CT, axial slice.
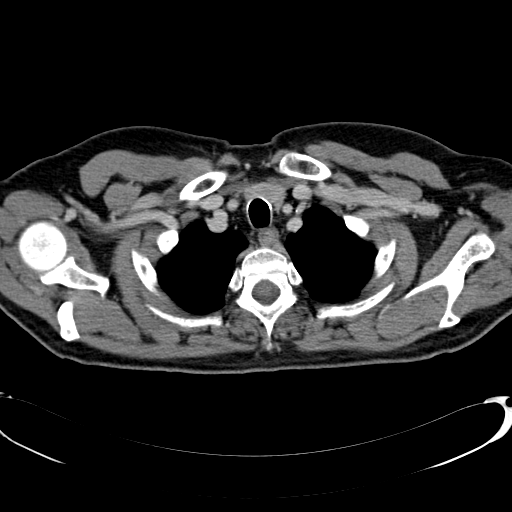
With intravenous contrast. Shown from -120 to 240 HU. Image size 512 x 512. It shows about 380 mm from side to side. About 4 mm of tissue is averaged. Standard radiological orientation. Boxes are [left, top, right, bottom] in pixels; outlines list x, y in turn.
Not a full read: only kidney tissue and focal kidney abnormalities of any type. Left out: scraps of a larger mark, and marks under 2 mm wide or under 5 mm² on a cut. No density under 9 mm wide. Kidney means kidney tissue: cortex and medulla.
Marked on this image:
The slice lies above the level of the kidneys, by roughly 23 cm; no kidney tissue is cut.